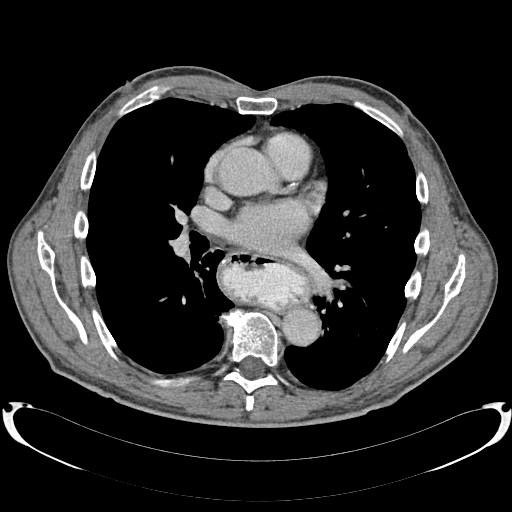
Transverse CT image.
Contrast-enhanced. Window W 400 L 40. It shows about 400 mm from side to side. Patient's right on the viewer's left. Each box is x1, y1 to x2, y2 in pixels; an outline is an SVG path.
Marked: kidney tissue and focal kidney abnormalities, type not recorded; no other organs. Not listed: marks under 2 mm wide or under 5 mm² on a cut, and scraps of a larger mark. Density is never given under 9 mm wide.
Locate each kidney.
The slice lies above the level of the kidneys, by roughly 7 cm; no kidney tissue is cut.
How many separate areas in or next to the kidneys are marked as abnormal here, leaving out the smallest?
None.